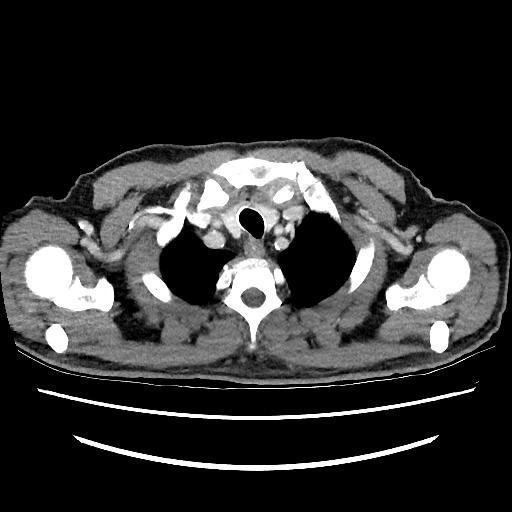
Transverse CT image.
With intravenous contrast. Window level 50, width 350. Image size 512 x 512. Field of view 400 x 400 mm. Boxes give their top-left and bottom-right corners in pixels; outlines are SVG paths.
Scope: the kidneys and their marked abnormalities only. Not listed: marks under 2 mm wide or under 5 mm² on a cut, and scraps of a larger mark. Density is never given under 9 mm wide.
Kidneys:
No kidney is on this slice, which lies roughly 22 cm above the level of the kidneys.